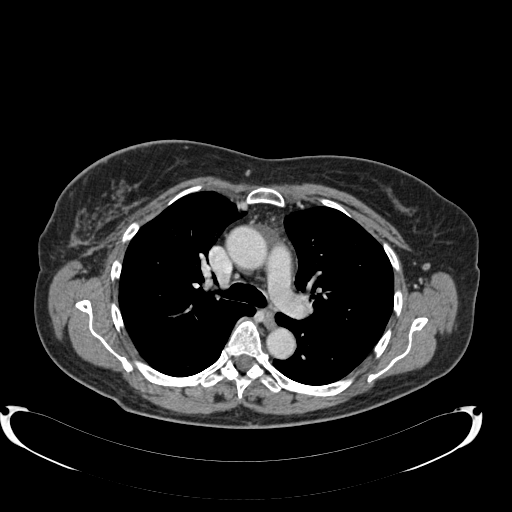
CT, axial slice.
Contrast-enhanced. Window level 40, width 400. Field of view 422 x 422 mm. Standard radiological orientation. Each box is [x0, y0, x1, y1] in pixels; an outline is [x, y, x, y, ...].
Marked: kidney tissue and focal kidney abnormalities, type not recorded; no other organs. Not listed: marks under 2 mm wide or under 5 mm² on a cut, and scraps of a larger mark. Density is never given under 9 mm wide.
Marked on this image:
No kidney is on this slice, which lies about 15 cm above the level of the kidneys.